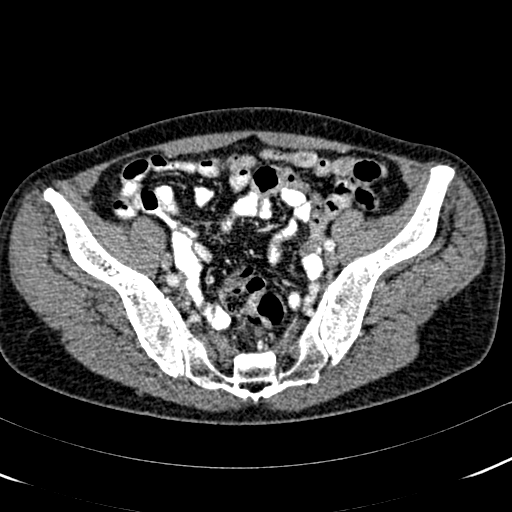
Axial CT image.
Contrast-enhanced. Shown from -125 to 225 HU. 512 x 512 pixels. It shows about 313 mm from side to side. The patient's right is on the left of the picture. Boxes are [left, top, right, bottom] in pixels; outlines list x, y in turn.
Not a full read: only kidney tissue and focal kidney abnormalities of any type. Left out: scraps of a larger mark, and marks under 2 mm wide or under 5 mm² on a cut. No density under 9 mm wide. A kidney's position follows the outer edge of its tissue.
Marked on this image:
This slice is about 11 cm below the level of the kidneys and shows no kidney.